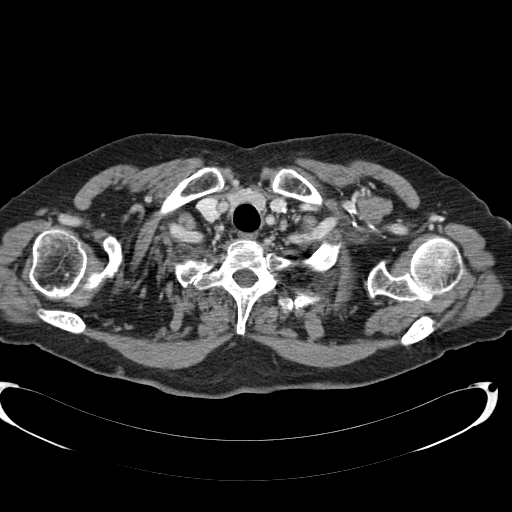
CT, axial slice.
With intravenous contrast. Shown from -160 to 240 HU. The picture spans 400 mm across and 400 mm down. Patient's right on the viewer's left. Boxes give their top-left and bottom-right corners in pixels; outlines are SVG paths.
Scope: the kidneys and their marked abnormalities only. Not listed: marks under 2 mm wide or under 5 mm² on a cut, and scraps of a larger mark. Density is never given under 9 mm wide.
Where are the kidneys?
No kidney is on this slice, which lies roughly 29 cm above the level of the kidneys.
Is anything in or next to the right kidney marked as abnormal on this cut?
No.
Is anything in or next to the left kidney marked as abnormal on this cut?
No.